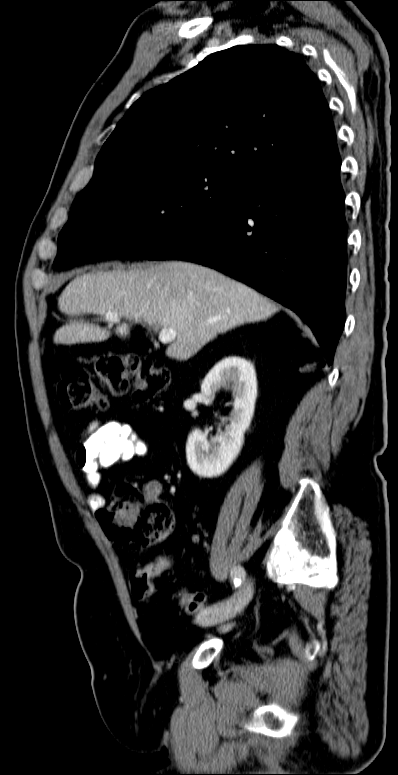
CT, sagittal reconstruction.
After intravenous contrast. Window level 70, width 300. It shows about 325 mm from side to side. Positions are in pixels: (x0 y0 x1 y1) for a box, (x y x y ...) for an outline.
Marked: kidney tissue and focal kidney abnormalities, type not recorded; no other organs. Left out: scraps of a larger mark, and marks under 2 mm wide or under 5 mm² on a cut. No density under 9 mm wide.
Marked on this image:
Right kidney tissue: (184 353 259 480).